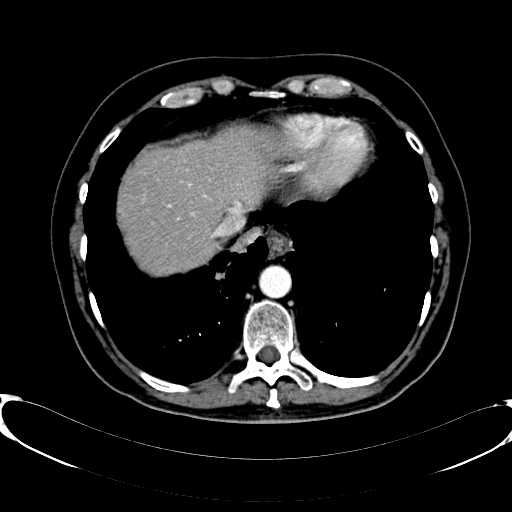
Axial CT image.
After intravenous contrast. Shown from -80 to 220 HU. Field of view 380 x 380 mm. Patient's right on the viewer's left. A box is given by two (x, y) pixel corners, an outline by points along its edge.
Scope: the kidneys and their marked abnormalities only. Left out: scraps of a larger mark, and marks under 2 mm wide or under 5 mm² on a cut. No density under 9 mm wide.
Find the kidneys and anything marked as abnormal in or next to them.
This slice is roughly 7 cm above the level of the kidneys and shows no kidney.